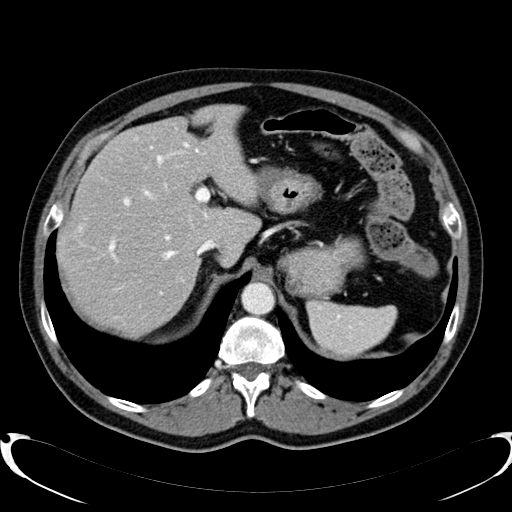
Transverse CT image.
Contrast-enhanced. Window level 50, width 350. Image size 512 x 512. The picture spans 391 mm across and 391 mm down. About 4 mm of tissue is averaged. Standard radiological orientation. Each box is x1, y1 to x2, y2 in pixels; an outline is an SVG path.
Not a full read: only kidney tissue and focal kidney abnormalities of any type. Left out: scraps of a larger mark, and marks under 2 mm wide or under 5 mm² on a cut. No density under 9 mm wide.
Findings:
No kidney is on this slice, which lies roughly 3 cm above the level of the kidney.